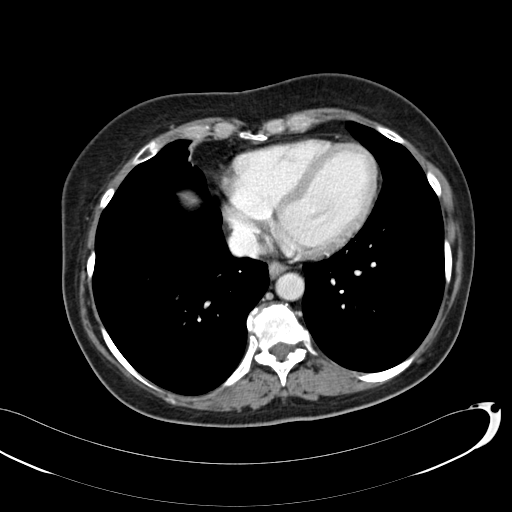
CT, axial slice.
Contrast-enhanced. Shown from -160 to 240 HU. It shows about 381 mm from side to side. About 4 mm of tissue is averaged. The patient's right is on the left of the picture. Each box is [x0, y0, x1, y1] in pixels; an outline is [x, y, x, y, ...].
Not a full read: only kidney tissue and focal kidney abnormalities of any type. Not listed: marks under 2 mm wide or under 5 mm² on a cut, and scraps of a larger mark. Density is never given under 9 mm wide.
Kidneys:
The slice lies above the level of the kidneys, by roughly 9 cm; no kidney tissue is cut.